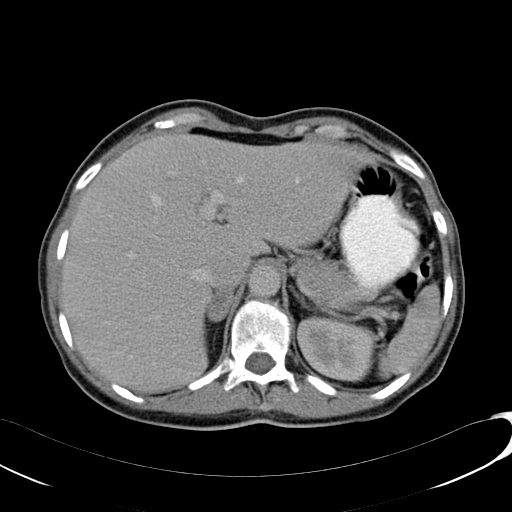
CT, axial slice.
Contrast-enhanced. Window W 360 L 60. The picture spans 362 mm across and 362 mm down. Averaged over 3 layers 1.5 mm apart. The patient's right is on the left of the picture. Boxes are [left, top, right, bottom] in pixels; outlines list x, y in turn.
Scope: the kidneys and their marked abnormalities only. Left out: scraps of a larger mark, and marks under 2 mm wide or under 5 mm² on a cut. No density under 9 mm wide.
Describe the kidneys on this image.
The right kidney ends at about this level. Left kidney tissue: outline [308, 318, 324, 318, 325, 320, 339, 322, 340, 324, 355, 325, 363, 330, 372, 332, 373, 348, 371, 357, 371, 368, 362, 379, 357, 380, 357, 382, 348, 382, 344, 380, 330, 378, 329, 376, 325, 376, 317, 372, 307, 362, 298, 344, 297, 328, 300, 322, 307, 320], cut through its upper third.
The left kidney shows no marked focal abnormality here.